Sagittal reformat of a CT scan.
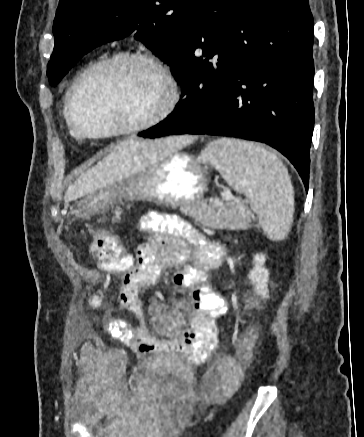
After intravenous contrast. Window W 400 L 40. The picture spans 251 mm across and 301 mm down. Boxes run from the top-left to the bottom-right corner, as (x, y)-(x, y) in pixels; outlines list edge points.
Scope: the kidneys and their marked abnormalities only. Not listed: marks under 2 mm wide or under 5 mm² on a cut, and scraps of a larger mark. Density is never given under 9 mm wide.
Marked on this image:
Left kidney (244, 256)-(270, 298).
The left kidney shows no marked lesion here.